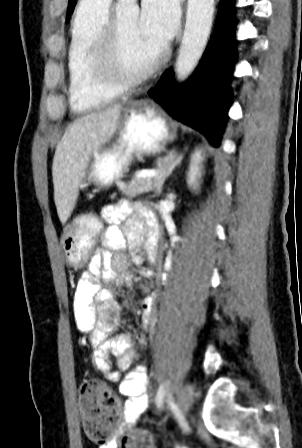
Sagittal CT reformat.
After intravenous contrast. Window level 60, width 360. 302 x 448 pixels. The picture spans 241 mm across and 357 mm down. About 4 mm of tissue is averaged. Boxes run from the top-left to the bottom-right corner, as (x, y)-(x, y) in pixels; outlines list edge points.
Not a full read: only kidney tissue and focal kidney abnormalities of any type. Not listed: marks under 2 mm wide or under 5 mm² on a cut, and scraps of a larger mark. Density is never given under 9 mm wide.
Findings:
Left kidney (188, 150)-(205, 187).
The left kidney shows no marked lesion here.